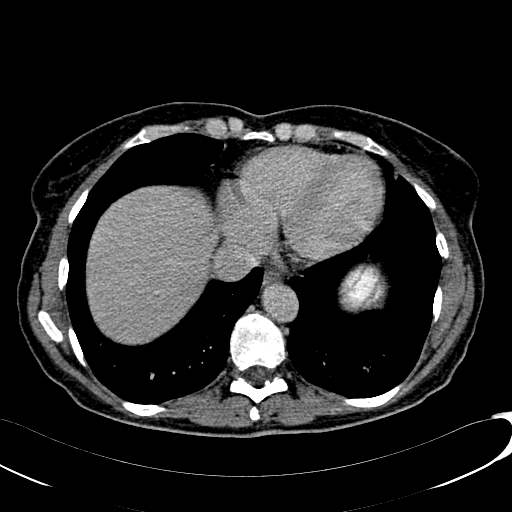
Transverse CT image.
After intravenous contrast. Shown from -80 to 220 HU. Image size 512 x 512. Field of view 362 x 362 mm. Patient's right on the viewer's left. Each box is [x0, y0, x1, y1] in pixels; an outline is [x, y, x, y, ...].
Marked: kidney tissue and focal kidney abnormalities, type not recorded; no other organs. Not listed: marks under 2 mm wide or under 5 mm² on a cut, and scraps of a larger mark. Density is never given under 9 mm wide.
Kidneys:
No kidney is on this slice, which lies roughly 3 cm above the level of the kidneys.